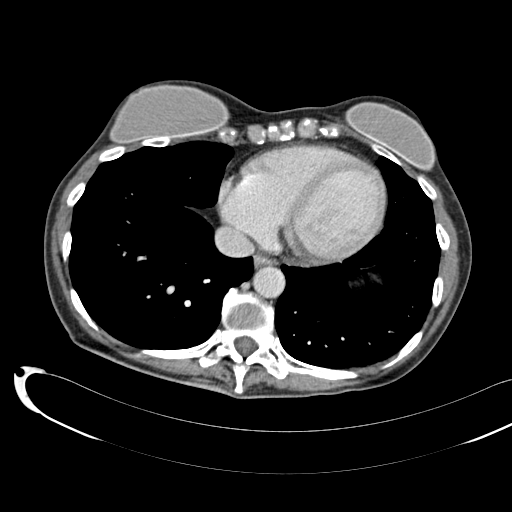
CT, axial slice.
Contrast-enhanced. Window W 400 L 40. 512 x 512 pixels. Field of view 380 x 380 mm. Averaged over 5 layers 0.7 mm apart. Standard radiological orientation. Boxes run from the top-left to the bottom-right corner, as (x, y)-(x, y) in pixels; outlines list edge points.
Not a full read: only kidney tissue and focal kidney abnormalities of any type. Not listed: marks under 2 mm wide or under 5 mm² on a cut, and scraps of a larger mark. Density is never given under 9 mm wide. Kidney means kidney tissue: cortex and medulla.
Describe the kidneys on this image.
This slice is about 4 cm above the level of the kidneys and shows no kidney.